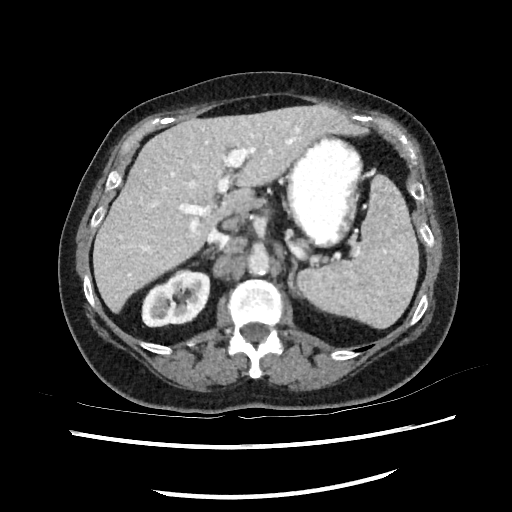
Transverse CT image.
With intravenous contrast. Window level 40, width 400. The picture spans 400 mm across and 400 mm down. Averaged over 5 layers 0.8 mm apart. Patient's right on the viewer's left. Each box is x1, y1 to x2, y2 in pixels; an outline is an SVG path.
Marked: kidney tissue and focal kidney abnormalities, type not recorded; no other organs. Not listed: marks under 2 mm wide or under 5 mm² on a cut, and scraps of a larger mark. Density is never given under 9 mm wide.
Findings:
Right kidney tissue: x1=140 y1=269 x2=212 y2=329; the slice crosses its upper pole. The left kidney is not seen on this cut.
5 by 4 mm abnormality of the right kidney, posterolateral part, at x1=158 y1=312 x2=166 y2=320.